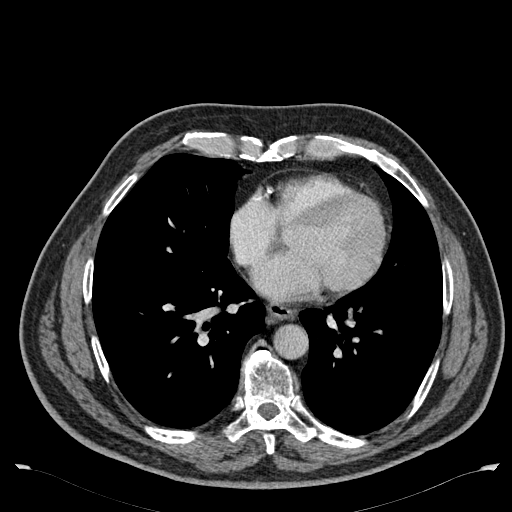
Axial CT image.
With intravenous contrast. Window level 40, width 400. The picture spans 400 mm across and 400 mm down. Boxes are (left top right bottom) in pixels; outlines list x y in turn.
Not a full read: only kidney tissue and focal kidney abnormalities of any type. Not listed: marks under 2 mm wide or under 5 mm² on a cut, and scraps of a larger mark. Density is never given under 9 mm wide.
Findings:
The slice lies above the level of the kidneys, by roughly 9 cm; no kidney tissue is cut.